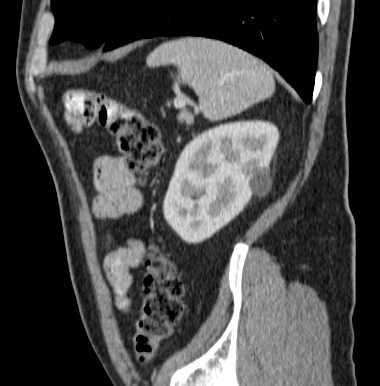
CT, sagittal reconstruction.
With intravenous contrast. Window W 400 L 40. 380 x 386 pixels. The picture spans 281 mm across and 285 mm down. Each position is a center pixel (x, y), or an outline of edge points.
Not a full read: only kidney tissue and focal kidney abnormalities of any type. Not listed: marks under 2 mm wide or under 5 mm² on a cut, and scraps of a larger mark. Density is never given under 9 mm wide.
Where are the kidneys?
Left kidney tissue: outline (239, 122) (259, 122) (261, 124) (271, 124) (275, 126) (279, 132) (279, 143) (273, 156) (273, 159) (268, 167) (258, 167) (251, 171) (252, 177) (249, 185) (251, 189) (257, 193) (249, 200) (245, 208) (237, 216) (218, 232) (216, 232) (213, 236) (204, 240) (200, 244) (187, 244) (168, 224) (164, 216) (164, 199) (171, 181) (172, 174) (175, 169) (176, 162) (179, 159) (180, 154) (184, 148) (198, 134) (201, 134) (206, 130) (217, 128) (219, 126) (225, 126) (227, 124) (237, 124).
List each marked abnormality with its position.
- 23 mm focal lesion of the left kidney, posterior mid portion, at center (261, 182); mean about 20 HU, hypodense to the adjacent parenchyma (130 HU).